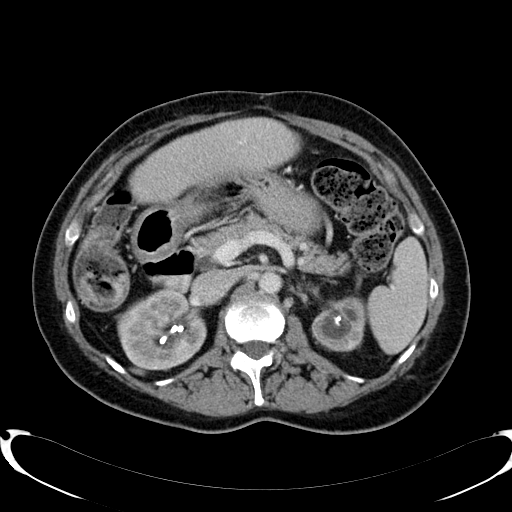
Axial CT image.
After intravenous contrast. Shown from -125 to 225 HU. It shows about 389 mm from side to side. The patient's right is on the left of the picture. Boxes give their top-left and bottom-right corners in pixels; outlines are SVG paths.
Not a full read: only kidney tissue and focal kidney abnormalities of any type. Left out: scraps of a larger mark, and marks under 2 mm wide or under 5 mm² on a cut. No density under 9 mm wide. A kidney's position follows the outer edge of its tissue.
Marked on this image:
Right kidney x1=117 y1=288 x2=207 y2=372. Left kidney x1=310 y1=297 x2=368 y2=354, at the level of its upper pole.
No focal abnormality is marked in either kidney on this image.